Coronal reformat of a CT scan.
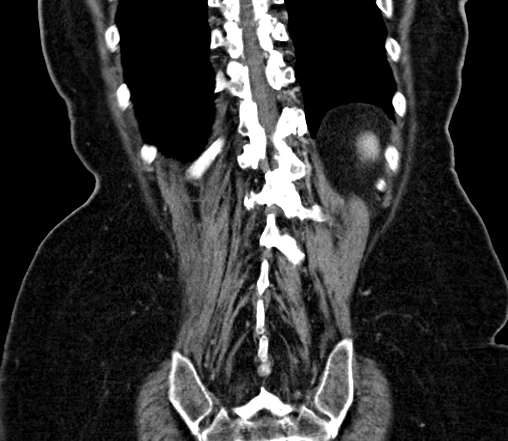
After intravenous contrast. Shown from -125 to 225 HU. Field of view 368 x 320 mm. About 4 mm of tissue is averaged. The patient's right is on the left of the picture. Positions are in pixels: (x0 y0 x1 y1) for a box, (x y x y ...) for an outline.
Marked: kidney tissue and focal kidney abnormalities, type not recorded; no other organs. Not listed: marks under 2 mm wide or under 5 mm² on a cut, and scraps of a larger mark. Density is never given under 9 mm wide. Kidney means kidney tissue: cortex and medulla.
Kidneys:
No right kidney on this image. Left kidney tissue: outline (365 135 374 137 380 144 378 149 378 155 375 159 369 158 365 155 361 155 359 153 359 147 358 146 364 138).
The left kidney shows no marked lesion here.